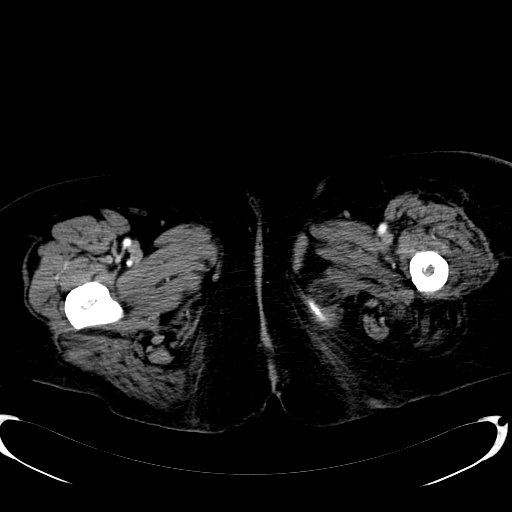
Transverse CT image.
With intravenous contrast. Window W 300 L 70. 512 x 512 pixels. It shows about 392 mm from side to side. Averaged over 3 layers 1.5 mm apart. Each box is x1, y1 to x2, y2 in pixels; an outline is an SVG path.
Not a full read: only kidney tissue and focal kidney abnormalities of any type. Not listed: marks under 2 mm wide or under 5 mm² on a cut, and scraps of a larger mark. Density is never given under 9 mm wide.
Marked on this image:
This slice is roughly 26 cm below the level of the kidneys and shows no kidney.